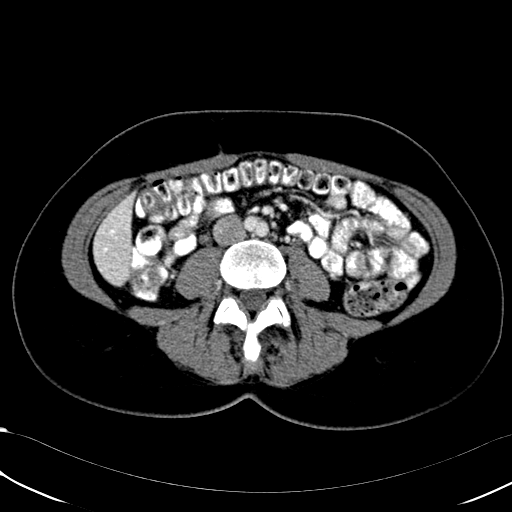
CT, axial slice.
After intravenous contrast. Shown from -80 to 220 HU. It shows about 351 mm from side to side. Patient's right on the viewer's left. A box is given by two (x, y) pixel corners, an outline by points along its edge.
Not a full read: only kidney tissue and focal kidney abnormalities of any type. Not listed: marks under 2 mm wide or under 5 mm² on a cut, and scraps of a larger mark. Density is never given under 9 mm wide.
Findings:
This slice is less than 3 cm below the level of the kidneys and shows no kidney.